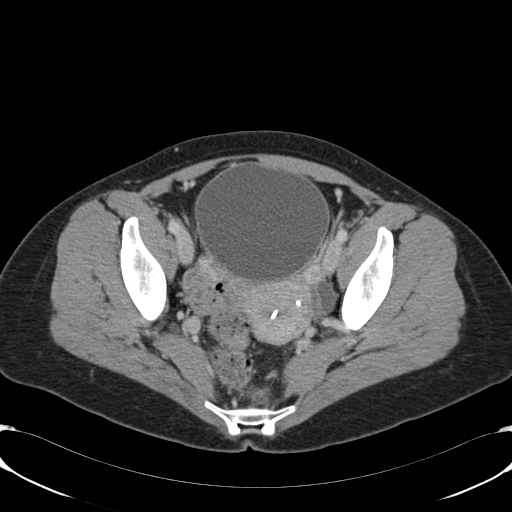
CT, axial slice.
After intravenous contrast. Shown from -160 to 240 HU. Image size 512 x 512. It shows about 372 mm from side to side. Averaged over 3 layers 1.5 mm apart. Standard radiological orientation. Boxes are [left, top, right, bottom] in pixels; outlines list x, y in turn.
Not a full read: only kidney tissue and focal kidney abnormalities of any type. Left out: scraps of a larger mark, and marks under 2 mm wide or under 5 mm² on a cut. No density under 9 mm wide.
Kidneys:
No kidney is on this slice, which lies about 11 cm below the level of the kidneys.